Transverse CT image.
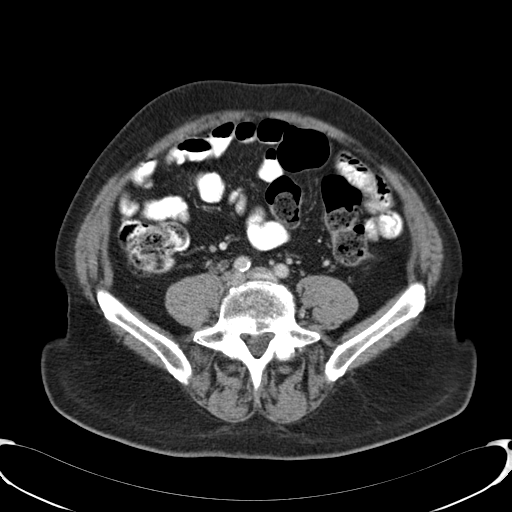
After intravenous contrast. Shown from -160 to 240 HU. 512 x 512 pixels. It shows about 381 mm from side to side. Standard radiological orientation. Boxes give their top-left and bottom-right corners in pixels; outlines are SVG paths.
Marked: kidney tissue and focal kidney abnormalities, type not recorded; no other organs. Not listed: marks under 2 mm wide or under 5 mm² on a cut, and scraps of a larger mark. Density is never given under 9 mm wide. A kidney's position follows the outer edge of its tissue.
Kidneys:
This slice is about 5 cm below the level of the kidneys and shows no kidney.